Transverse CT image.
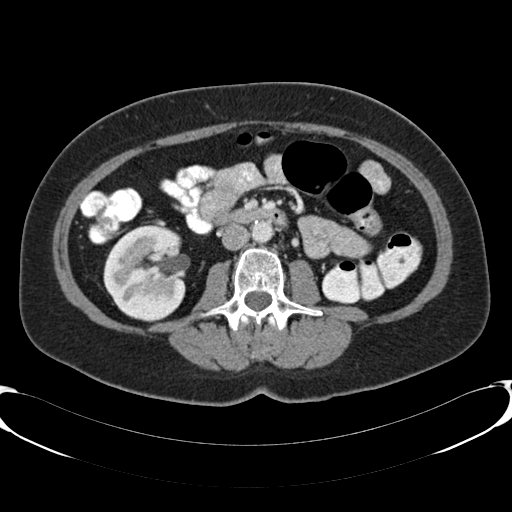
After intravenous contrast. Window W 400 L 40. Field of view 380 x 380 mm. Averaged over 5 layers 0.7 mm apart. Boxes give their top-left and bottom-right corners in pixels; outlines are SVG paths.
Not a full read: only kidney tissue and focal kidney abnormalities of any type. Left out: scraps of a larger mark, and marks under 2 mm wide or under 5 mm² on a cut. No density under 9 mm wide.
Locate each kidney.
Right kidney x1=102 y1=224 x2=188 y2=323; the slice crosses its middle third. The left renal fossa holds no kidney.
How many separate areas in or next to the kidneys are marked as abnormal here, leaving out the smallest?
None.
No focal abnormality is marked in the right kidney on this image.